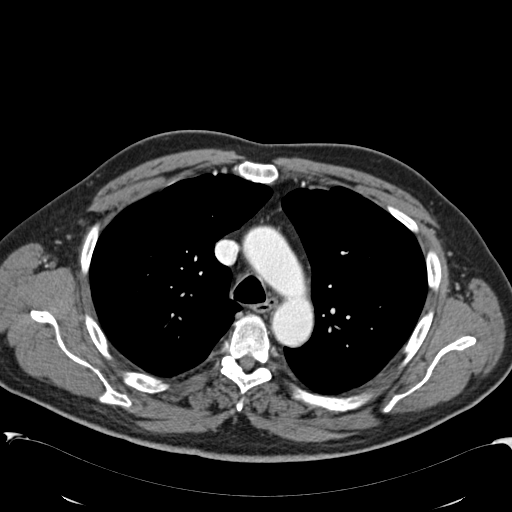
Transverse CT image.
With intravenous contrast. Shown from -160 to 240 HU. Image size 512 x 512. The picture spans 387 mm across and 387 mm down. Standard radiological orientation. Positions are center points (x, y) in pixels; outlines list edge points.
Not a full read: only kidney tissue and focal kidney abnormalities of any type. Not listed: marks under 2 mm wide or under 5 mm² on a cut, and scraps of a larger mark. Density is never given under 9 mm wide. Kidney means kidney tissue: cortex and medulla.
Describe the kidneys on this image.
This slice is roughly 18 cm above the level of the kidneys and shows no kidney.